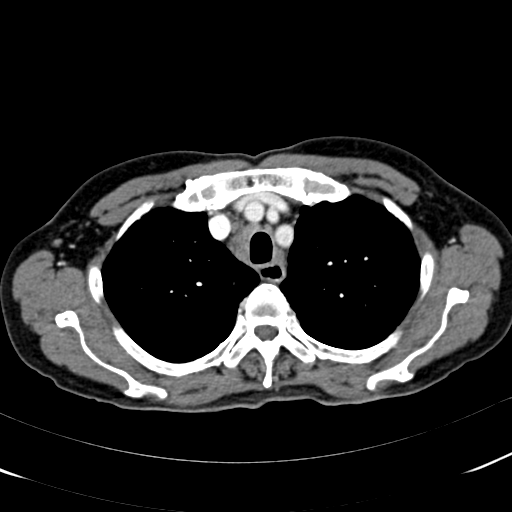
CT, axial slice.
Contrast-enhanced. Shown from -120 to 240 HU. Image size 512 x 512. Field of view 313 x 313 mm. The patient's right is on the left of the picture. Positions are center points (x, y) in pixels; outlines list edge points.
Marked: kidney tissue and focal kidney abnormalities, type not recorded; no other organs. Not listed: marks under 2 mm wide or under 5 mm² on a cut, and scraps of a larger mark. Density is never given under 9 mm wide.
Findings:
The slice lies above the level of the kidneys, by roughly 18 cm; no kidney tissue is cut.